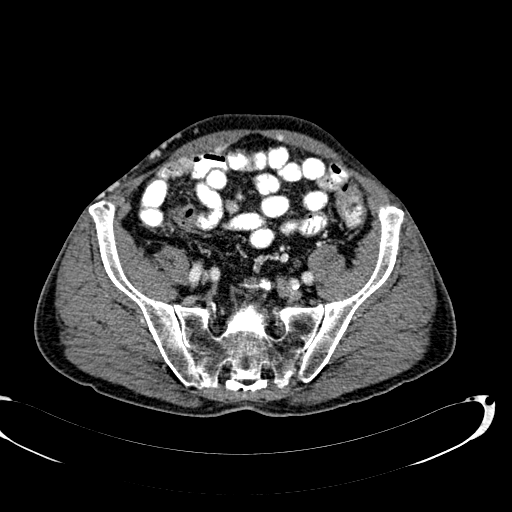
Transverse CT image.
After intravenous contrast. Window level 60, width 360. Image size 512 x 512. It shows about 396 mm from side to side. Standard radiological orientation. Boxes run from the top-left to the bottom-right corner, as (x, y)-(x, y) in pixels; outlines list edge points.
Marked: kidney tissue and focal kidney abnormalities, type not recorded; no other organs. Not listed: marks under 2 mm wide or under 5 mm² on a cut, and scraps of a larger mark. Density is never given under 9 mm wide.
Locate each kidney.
The slice lies below the level of the kidney, by roughly 8 cm; no kidney tissue is cut.
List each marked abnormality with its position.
None.